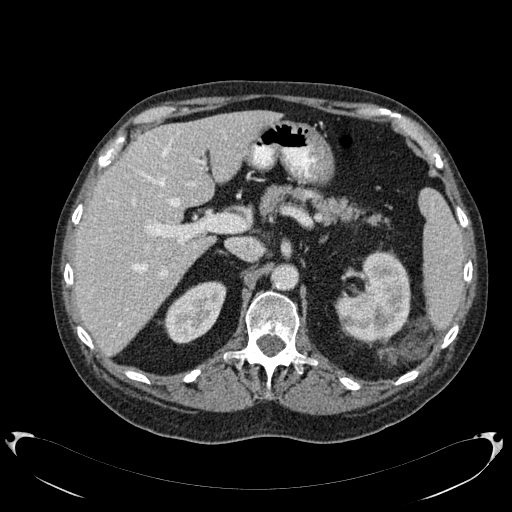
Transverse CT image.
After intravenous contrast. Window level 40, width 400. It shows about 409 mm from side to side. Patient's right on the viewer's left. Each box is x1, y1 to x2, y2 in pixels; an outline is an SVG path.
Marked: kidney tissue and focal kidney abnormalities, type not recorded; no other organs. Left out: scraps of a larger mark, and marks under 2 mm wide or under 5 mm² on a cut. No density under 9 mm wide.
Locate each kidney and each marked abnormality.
Right kidney tissue: outline M214 282L224 285L225 298L222 309L220 310L218 318L212 326V328L201 335L200 337L195 338L192 341H188L186 343L174 342L170 337L165 325L166 314L168 313L170 307L172 306L175 300L181 297L189 289L196 287L199 284Z, cut through its upper third. Left kidney tissue: in two parts, outline M375 253L392 255L401 262L405 268L409 280L410 289V308L407 318L401 328L390 339L394 345L388 349L383 356L379 349V346L382 345H381H375L357 340L349 334L345 328V325H348L351 323L349 321V318L347 317L341 320L338 316L336 305L337 300L342 296L352 298L362 292L366 282L364 274V263L370 255Z and outline M421 319L425 320L429 324L432 330V340L429 347L421 346L417 342L402 343L408 336Z.
Lesion of the left kidney, at x1=342 y1=316 x2=352 y2=326; seen only at its margin on this cut. The left kidney has a lesion of 36 mm, posterior part, at x1=382 y1=341 x2=429 y2=363; attenuation near 5 HU.
The right kidney shows no marked lesion here.
Summary: two marked lesions.